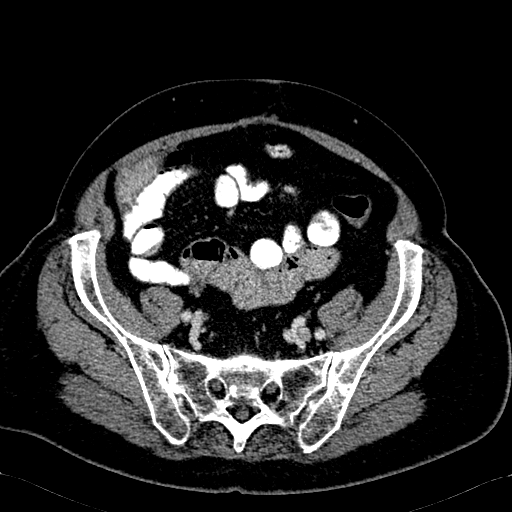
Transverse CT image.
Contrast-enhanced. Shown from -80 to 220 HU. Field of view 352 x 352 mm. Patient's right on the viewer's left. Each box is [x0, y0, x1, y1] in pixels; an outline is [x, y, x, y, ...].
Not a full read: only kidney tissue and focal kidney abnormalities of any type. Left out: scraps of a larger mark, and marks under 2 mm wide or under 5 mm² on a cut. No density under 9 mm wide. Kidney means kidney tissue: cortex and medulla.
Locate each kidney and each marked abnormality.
This slice is roughly 8 cm below the level of the kidney and shows no kidney.